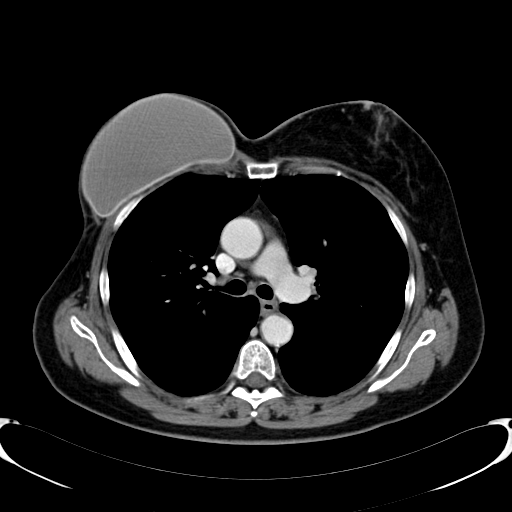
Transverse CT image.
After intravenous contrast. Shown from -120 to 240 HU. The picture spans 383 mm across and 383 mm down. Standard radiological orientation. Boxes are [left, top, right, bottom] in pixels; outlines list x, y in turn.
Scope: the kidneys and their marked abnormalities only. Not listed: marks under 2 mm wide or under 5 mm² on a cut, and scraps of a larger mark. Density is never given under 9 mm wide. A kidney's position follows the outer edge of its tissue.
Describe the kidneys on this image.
No kidney is on this slice, which lies roughly 16 cm above the level of the kidneys.